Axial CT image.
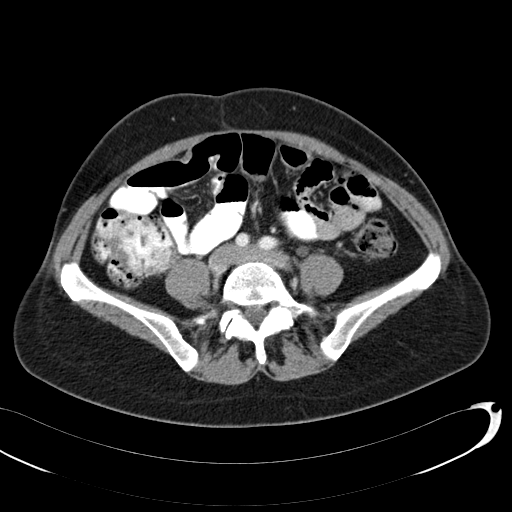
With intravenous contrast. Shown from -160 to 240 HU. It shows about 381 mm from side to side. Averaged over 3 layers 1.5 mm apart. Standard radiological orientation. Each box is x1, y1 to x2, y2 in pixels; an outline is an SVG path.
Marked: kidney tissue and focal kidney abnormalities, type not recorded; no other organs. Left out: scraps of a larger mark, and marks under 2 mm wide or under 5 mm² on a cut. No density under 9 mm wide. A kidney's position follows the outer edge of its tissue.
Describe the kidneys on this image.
This slice is roughly 4 cm below the level of the kidneys and shows no kidney.